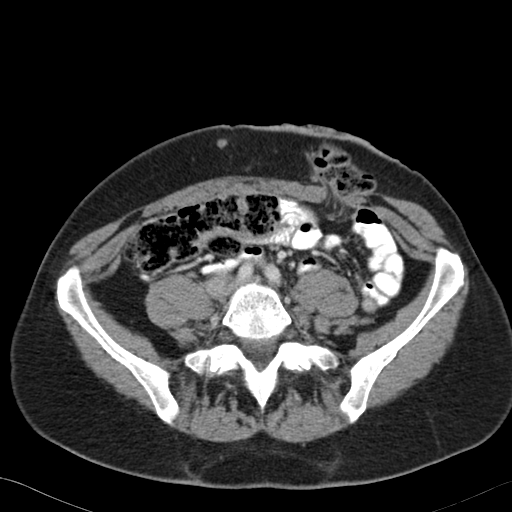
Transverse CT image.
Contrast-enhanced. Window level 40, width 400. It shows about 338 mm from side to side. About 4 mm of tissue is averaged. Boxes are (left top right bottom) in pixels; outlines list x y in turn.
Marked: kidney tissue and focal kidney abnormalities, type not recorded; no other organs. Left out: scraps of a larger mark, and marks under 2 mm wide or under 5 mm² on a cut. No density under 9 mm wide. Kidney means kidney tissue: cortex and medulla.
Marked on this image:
The slice lies below the level of the kidneys, by roughly 4 cm; no kidney tissue is cut.